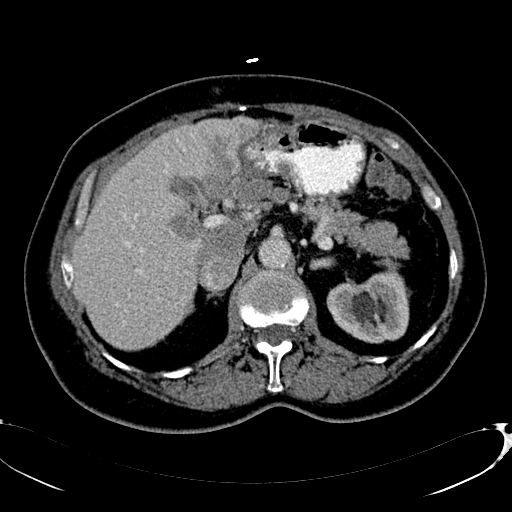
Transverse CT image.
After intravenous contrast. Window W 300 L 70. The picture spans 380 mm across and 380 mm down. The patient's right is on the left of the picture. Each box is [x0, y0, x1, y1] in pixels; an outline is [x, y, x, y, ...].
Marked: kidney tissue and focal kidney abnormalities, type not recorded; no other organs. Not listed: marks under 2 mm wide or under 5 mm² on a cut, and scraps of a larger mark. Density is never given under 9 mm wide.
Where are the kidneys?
The right kidney is not seen on this cut. Left kidney tissue: [325, 271, 411, 346].
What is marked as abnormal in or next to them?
No focal lesion is recorded in the left kidney on this cut.